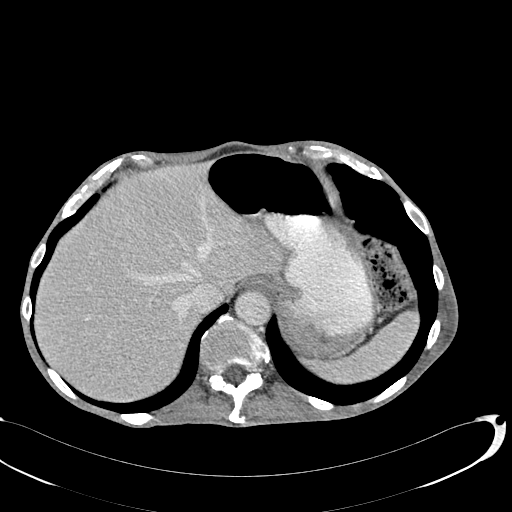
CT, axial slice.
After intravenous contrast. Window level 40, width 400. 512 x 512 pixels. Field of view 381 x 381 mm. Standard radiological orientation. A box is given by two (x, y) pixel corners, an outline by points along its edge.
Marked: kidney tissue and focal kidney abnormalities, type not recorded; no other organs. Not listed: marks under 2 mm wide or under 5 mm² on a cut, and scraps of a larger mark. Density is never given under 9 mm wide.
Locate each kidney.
No kidney is on this slice, which lies about 8 cm above the level of the kidney.
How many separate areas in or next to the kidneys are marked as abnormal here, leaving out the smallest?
None.